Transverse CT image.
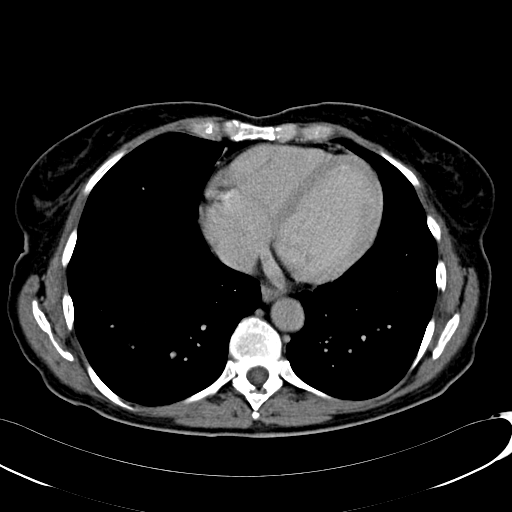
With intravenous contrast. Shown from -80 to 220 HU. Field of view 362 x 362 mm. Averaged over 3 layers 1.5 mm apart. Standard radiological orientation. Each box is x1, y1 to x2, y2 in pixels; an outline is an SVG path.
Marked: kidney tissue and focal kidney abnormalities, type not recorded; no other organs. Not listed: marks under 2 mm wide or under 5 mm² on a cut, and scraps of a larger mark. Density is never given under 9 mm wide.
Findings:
This slice is roughly 5 cm above the level of the kidneys and shows no kidney.